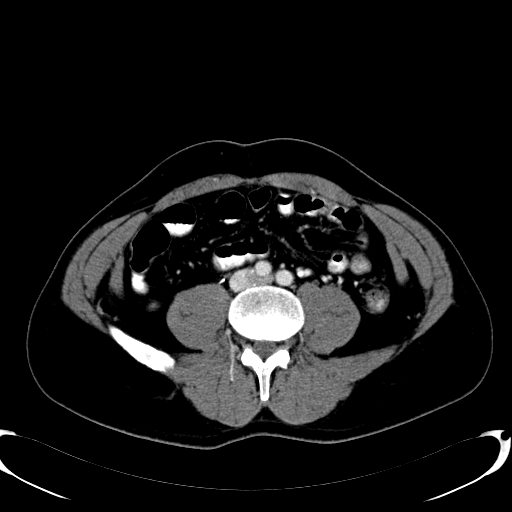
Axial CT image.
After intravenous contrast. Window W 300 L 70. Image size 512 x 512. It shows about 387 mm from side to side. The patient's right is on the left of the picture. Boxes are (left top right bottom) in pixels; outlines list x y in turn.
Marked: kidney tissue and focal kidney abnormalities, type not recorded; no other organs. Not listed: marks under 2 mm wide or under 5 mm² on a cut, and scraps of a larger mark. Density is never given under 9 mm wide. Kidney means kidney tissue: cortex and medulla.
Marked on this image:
No kidney is on this slice, which lies roughly 6 cm below the level of the kidney.